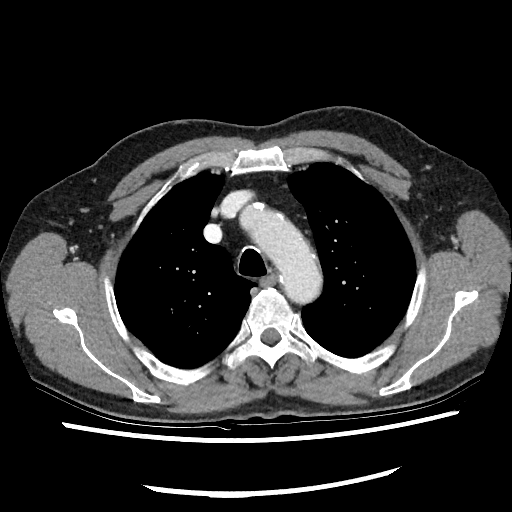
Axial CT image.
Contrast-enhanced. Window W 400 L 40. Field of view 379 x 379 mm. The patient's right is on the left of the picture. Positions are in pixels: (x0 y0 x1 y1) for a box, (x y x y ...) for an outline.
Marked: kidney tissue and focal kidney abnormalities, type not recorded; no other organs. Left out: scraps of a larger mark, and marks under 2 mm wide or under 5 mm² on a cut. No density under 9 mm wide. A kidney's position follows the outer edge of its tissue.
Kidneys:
No kidney is on this slice, which lies roughly 22 cm above the level of the kidneys.